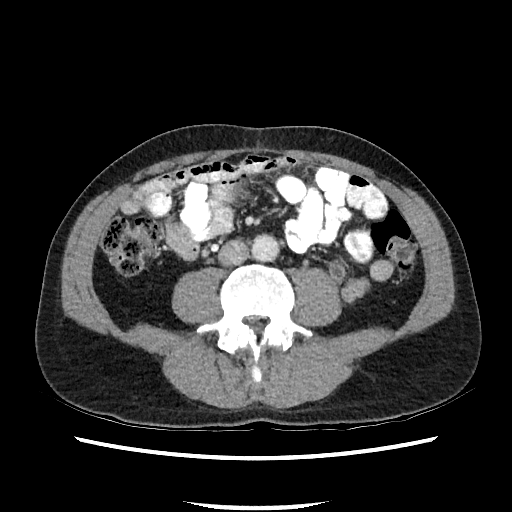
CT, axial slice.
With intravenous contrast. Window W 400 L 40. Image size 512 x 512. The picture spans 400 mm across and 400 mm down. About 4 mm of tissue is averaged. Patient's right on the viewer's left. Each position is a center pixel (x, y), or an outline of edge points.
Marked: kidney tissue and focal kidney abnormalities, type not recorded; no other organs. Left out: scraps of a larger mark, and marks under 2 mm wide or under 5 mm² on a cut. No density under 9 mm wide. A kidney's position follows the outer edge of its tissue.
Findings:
No kidney is on this slice, which lies roughly 3 cm below the level of the kidneys.